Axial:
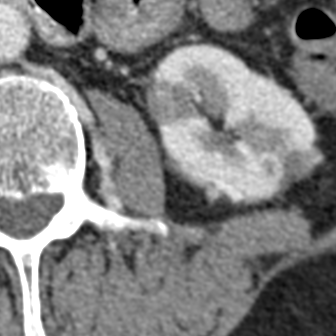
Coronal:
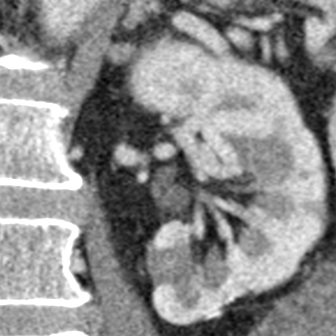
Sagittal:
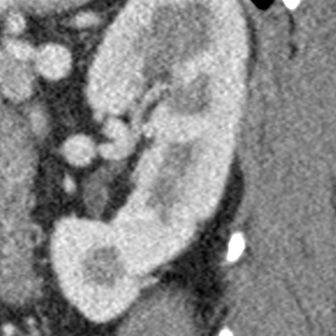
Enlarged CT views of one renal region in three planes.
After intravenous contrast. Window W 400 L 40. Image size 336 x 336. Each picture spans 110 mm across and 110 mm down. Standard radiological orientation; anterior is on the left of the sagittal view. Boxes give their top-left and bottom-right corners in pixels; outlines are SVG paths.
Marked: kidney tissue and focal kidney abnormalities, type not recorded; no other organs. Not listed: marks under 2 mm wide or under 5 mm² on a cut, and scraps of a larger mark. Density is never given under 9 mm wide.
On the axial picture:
Left kidney tissue: outline M196 45L224 49L226 52L239 58L247 67L281 86L300 104L304 112L310 116L316 128V132L319 135L321 158L315 164L314 168L312 167L308 169L306 167L308 157L304 153L298 151L284 153L281 157V162L291 185L281 188L269 198L251 203H237L232 200L215 198L194 182L184 177L177 170L176 166L170 161L164 145L161 142L158 130L159 123L174 122L198 113H205L220 142L224 144L232 142L236 136L233 129L228 128L219 116L210 114L202 105H197L180 86L165 79H153V72L158 65L175 49Z, cut through its lower pole.
18 x 14 mm abnormality of the left kidney, medial part, at x1=146 y1=77 x2=199 y2=126; average density 65 HU, hypodense to the adjacent parenchyma (125 HU). Abnormality of the left kidney, posterolateral part, 10 x 10 mm, at x1=278 y1=148 x2=310 y2=183; about 30 HU inside, hypodense to the adjacent parenchyma (110 HU).
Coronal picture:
Left kidney tissue: in two parts, outline M163 42L190 45L216 59L240 60L245 63H250L280 79L291 93L302 120L310 130L320 151L322 176L325 187L322 229L312 246L303 255L298 268L287 281L270 291L245 294L227 306L214 319L199 321L185 326L168 321L158 312L153 300L154 284L167 285L180 293H185L195 281L198 273L193 258L197 257L202 261L214 253H221L226 247L227 240L230 238L234 239L239 234L245 225L244 213L252 203V193L250 190L251 180L248 177L243 179H228L221 177L217 173L220 167L215 159L216 152L205 142L204 137L192 120L182 113L154 112L143 106L135 97L134 75L140 58L156 45Z and x1=146 y1=217 x2=199 y2=260.
Abnormality of the left kidney, medial lower pole, 18 x 16 mm, at x1=144 y1=241 x2=200 y2=296.
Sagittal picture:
Left kidney tissue: outline M128 0H239L249 43V56L246 63V95L242 102L237 143L227 182L222 190L219 203L211 216L206 220L199 221L200 227L189 244L156 270L141 285L135 293L133 300L121 313L106 321L97 322L88 320L66 298L54 270L53 240L57 225L69 216L98 221H109L113 219L131 195L134 185V173L150 145V139L145 132L146 122L150 118L152 112V109L148 104H139L129 113H97L93 111L86 99L88 72L92 67L97 50Z.
15 x 13 mm abnormality of the left kidney, lower pole, at x1=78 y1=245 x2=128 y2=289.
The abnormality at x1=146 y1=77 x2=199 y2=126 (axial), x1=144 y1=241 x2=200 y2=296 (coronal) and x1=78 y1=245 x2=128 y2=289 (sagittal) is one and the same: left kidney, medial lower pole, 17 mm wide, 15 mm deep and 17 mm tall on these cuts.